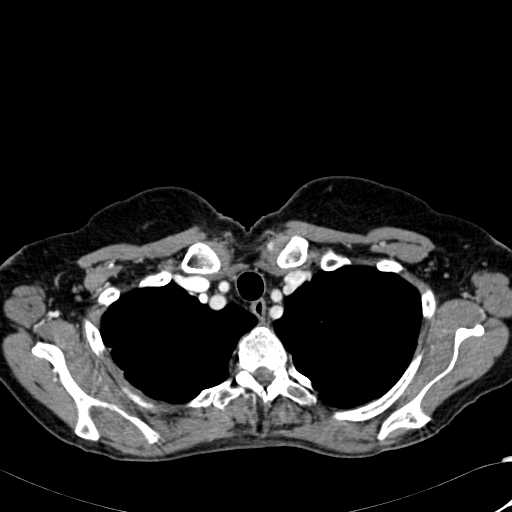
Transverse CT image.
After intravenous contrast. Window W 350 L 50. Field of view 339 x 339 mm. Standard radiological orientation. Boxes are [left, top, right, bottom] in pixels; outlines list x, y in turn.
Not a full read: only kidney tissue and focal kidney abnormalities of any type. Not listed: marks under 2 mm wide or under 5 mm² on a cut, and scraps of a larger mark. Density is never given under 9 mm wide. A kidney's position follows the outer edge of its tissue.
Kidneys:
The slice lies above the level of the kidney, by about 24 cm; no kidney tissue is cut.